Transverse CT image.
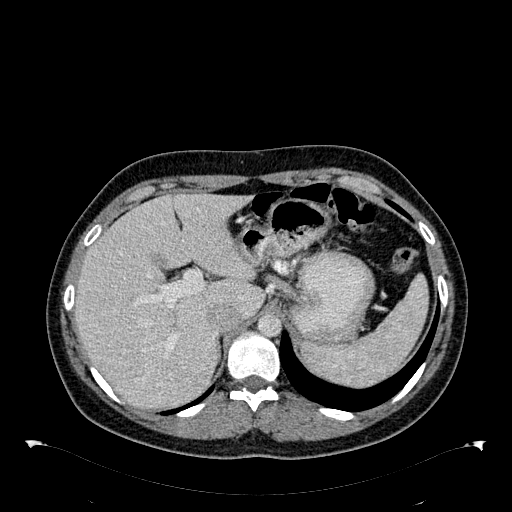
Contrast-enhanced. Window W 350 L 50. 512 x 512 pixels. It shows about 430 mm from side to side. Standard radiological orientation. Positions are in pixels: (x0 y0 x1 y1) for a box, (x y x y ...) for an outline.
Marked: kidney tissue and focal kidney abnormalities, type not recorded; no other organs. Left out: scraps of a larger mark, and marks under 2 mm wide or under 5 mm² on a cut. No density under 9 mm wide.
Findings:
The slice lies above the level of the kidneys, by less than 3 cm; no kidney tissue is cut.